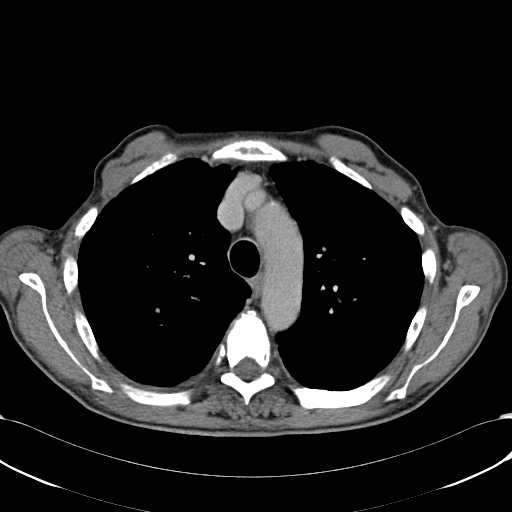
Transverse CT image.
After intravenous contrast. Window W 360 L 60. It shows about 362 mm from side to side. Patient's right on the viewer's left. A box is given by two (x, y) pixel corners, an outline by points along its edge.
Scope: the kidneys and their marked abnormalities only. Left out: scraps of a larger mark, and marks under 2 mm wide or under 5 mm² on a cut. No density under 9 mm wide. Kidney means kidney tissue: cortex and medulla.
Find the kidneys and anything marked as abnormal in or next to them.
No kidney is on this slice, which lies about 21 cm above the level of the kidneys.